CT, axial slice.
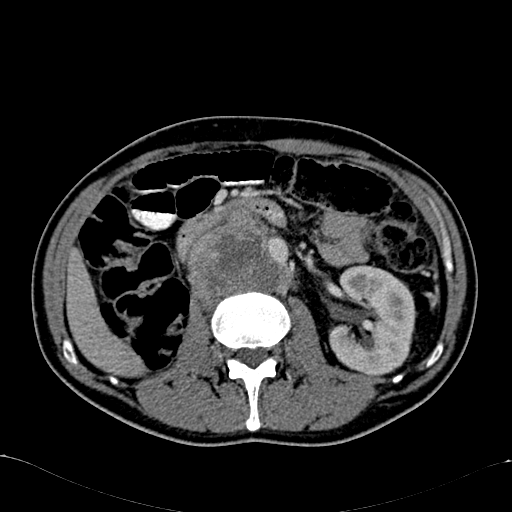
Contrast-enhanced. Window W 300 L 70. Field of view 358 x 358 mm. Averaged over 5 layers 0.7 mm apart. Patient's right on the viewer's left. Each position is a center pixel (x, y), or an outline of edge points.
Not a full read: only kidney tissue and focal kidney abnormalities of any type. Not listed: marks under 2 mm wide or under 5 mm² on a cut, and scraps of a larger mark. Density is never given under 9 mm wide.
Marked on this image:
There is no right kidney. Left kidney tissue: outline (355, 266) (373, 266) (379, 269) (386, 270) (408, 287) (410, 294) (413, 297) (413, 302) (415, 303) (415, 329) (413, 330) (412, 342) (410, 343) (408, 359) (403, 363) (402, 366) (394, 370) (392, 373) (389, 373) (388, 375) (365, 375) (364, 373) (358, 372) (357, 370) (348, 368) (340, 362) (338, 357) (333, 352) (332, 347) (330, 346) (330, 330) (334, 329) (336, 326) (346, 326) (347, 328) (349, 328) (350, 331) (355, 335) (355, 337) (367, 348) (371, 348) (373, 343) (375, 342) (373, 342) (373, 330) (375, 329) (375, 320) (378, 318) (376, 317) (375, 310) (370, 306) (368, 301) (365, 299) (357, 297) (350, 298) (340, 285) (340, 277) (343, 273) (350, 267), cut through its interpolar region.
No abnormality is recorded in the left kidney on this cut.